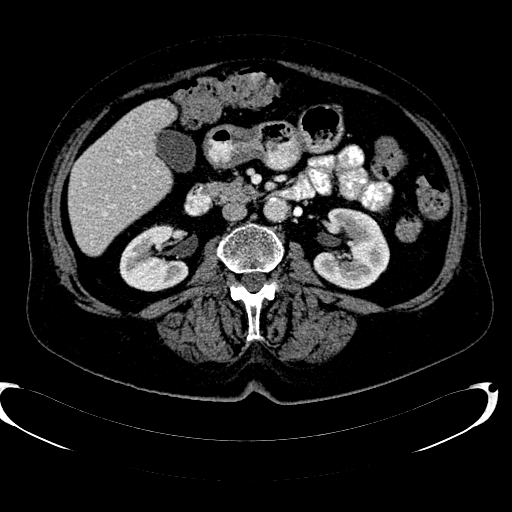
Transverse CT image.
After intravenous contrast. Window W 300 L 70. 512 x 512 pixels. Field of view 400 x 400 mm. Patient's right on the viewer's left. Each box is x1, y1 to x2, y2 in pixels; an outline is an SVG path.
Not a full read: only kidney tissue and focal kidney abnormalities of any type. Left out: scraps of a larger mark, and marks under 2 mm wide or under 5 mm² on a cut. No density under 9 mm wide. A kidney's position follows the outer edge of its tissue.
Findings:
Right kidney x1=118 y1=223 x2=190 y2=293; the slice crosses its mid portion. Left kidney tissue: x1=313 y1=206 x2=392 y2=291; the slice crosses its mid portion.
No focal lesion is recorded in the right kidney on this cut.